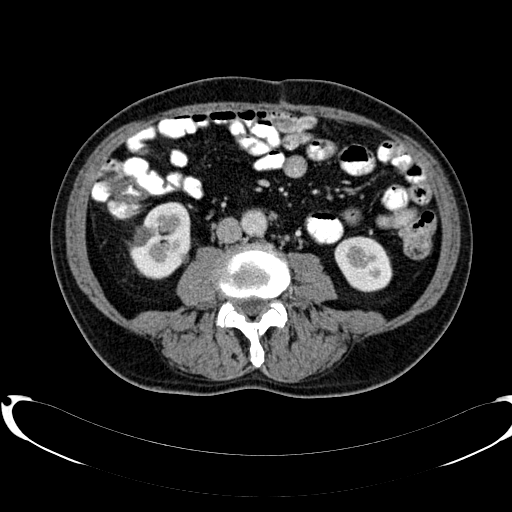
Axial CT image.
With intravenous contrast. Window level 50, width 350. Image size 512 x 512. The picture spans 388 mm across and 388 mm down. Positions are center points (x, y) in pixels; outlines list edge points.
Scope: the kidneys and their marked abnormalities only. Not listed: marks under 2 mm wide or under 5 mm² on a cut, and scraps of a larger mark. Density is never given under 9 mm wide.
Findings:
Right kidney tissue: outline (169, 202) (179, 203) (185, 207) (189, 212) (191, 223) (190, 249) (188, 252) (189, 255) (183, 254) (180, 257) (184, 264) (180, 265) (176, 271) (170, 274) (168, 277) (162, 278) (161, 280) (156, 280) (155, 278) (144, 276) (137, 269) (135, 262) (132, 259) (131, 245) (134, 244) (136, 246) (142, 246) (149, 240) (152, 235) (152, 232) (143, 227) (146, 216) (153, 208), cut through its lower pole. Left kidney tissue: outline (355, 236) (362, 236) (363, 238) (368, 238) (377, 241) (385, 249) (389, 258) (391, 259) (392, 278) (385, 288) (376, 290) (375, 292) (362, 292) (361, 290) (355, 289) (346, 280) (342, 272) (340, 271) (339, 266) (336, 264) (336, 245) (344, 239) (354, 238); the slice crosses its lower pole.
The right kidney has a lesion of 17 x 14 mm, lateral part, at center (143, 236); mean about 25 HU, hypodense to the adjacent parenchyma (145 HU).
Lesion of the right kidney, posteromedial part, 7 x 7 mm, at center (184, 258).
The left kidney shows no marked lesion here.